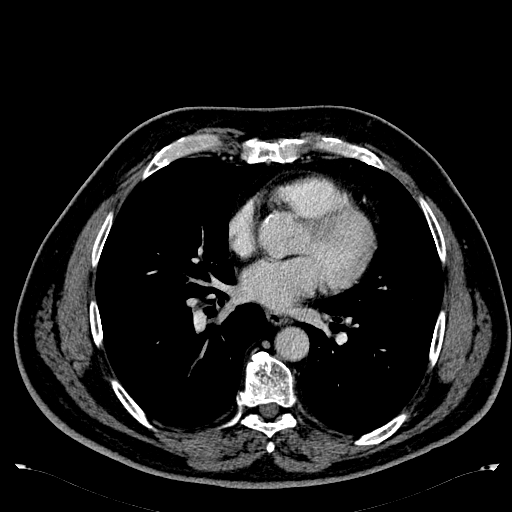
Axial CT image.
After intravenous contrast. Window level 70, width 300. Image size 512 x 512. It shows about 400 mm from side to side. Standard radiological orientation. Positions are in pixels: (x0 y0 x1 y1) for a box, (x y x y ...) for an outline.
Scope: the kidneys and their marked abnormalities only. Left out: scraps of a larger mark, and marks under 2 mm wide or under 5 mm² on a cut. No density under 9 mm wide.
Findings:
No kidney is on this slice, which lies roughly 11 cm above the level of the kidneys.